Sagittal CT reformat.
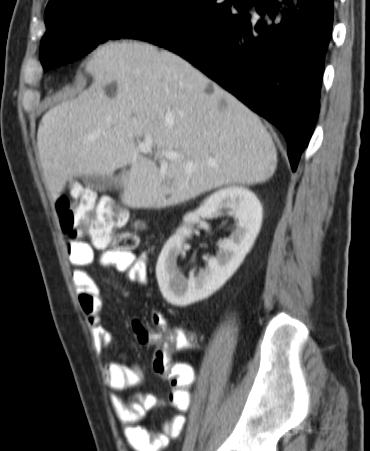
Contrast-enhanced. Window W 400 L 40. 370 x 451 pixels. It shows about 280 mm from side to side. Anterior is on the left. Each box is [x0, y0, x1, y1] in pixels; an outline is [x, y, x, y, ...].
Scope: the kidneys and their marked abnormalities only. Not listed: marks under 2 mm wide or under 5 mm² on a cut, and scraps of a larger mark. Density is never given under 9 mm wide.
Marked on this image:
Right kidney tissue: [154, 185, 265, 309].